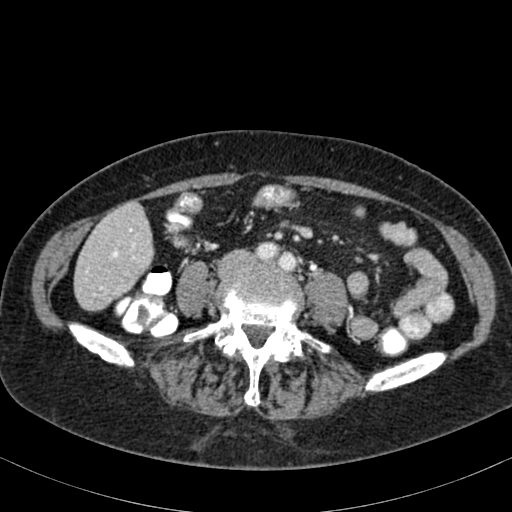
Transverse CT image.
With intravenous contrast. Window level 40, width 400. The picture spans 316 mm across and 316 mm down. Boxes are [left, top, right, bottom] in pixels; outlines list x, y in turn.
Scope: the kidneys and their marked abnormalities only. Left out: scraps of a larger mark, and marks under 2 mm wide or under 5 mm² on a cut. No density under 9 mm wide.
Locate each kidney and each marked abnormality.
The slice lies below the level of the kidneys, by roughly 4 cm; no kidney tissue is cut.